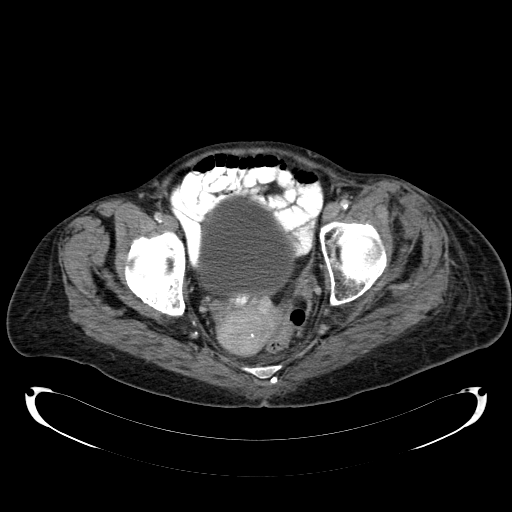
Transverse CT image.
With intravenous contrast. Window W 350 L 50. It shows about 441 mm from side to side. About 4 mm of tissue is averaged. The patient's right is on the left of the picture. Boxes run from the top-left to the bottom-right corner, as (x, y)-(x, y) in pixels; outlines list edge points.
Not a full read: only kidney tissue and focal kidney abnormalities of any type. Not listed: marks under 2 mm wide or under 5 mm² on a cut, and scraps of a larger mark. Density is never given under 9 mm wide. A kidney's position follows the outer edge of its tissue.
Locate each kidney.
No kidney is on this slice, which lies roughly 9 cm below the level of the kidneys.
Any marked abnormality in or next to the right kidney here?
No.
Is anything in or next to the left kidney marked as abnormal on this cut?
No.